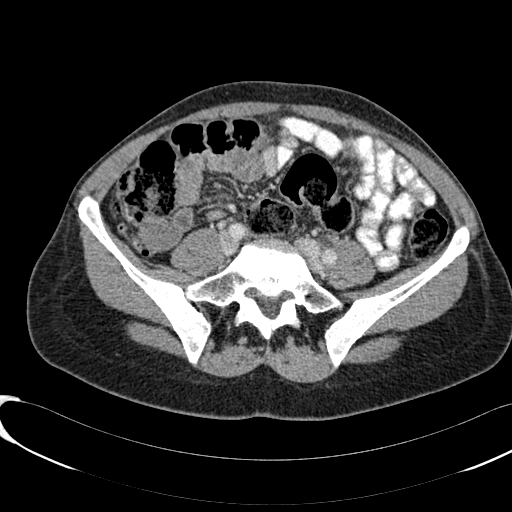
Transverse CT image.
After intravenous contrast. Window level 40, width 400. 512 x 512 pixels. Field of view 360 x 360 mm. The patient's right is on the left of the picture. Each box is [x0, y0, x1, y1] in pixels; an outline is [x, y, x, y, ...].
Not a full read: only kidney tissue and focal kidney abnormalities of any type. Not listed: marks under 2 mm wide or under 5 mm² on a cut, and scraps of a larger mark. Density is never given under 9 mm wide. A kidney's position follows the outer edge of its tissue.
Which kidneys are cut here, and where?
The slice lies below the level of the kidneys, by about 5 cm; no kidney tissue is cut.
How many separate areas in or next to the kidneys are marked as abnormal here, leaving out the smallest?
None.